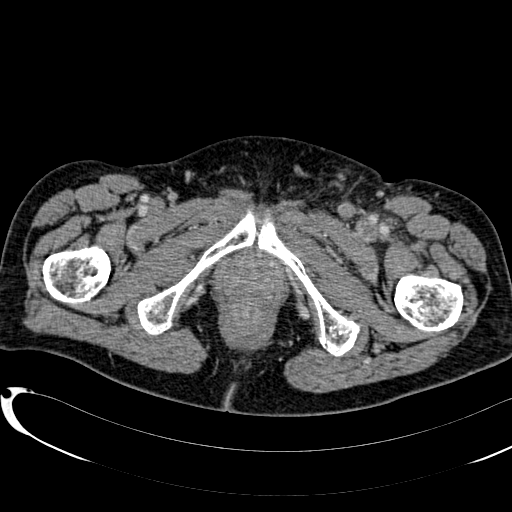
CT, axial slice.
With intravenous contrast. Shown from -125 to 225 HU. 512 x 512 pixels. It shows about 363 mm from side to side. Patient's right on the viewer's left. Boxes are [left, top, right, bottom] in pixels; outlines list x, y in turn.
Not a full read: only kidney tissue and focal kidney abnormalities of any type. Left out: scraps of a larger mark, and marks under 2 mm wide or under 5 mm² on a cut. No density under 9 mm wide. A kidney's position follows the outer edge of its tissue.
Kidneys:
No kidney is on this slice, which lies roughly 16 cm below the level of the kidneys.